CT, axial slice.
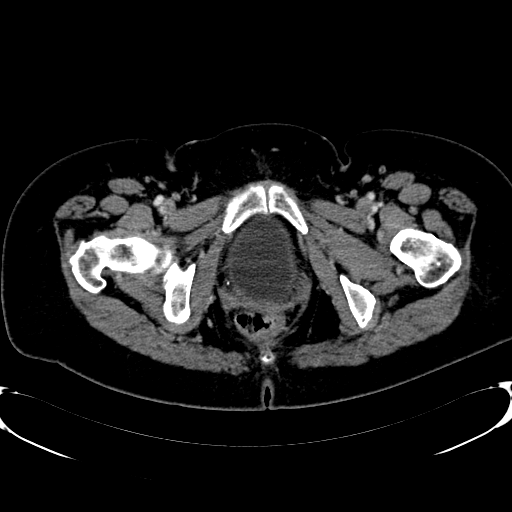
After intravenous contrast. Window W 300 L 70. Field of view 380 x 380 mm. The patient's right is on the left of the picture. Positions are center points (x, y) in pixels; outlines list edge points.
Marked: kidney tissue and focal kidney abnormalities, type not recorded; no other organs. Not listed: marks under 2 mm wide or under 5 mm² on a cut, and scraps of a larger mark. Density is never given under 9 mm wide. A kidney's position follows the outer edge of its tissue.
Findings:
This slice is roughly 18 cm below the level of the kidney and shows no kidney.